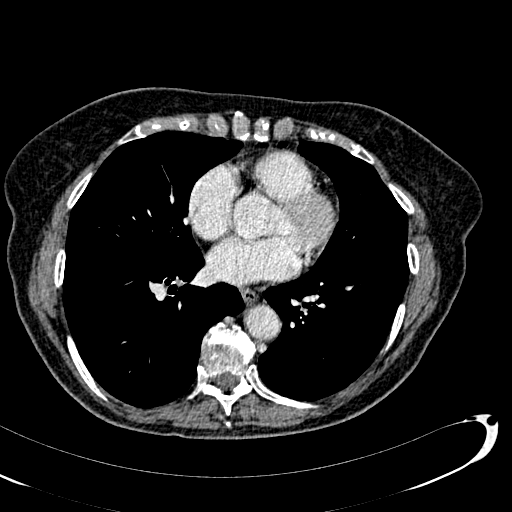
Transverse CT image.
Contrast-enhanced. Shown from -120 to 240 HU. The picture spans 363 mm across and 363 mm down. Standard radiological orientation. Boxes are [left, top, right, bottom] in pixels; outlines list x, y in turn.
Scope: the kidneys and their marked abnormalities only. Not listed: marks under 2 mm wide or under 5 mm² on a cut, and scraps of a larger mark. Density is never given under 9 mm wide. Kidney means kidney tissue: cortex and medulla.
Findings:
No kidney is on this slice, which lies roughly 10 cm above the level of the kidneys.